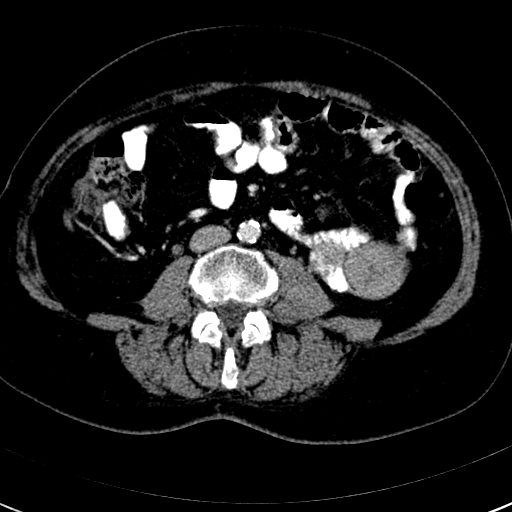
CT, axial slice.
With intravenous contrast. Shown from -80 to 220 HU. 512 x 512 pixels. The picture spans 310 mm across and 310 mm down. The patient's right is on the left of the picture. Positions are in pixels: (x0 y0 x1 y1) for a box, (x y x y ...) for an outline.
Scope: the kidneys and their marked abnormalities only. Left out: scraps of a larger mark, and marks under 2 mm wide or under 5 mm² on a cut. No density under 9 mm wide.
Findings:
No kidney is on this slice, which lies less than 3 cm below the level of the kidneys.